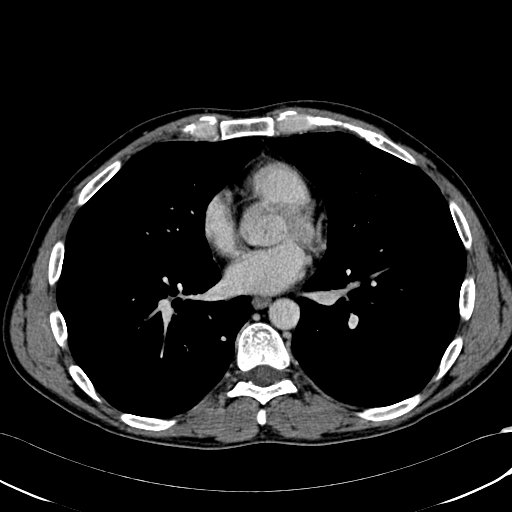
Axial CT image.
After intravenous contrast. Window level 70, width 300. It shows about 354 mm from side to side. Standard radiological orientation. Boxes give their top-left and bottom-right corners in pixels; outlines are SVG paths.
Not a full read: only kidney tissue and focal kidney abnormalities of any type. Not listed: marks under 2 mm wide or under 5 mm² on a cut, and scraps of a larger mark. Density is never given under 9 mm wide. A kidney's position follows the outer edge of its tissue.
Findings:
The slice lies above the level of the kidneys, by about 12 cm; no kidney tissue is cut.